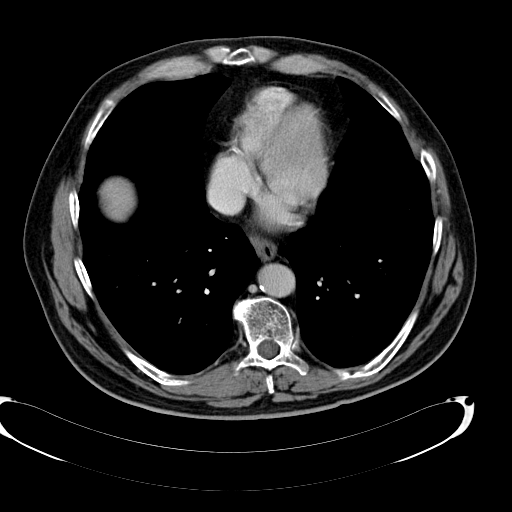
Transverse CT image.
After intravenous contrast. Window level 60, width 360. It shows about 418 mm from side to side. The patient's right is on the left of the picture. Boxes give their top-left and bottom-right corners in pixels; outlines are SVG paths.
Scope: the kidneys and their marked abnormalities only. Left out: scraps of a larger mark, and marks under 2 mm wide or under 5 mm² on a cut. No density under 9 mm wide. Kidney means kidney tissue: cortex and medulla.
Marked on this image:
The slice lies above the level of the kidneys, by roughly 9 cm; no kidney tissue is cut.